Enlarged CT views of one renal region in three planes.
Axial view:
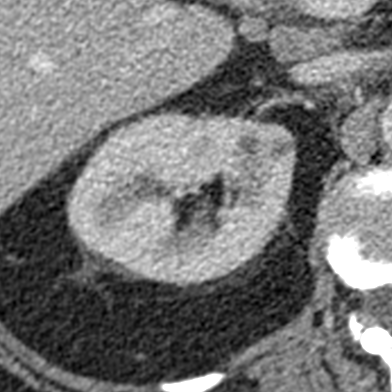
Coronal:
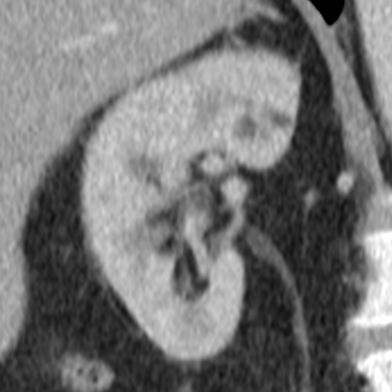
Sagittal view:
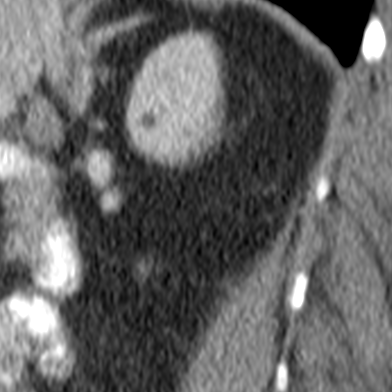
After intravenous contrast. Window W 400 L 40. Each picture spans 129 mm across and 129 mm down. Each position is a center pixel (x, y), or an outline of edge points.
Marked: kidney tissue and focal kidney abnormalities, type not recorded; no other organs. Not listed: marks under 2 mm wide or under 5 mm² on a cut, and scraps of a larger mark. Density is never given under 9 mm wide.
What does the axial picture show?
Right kidney tissue: outline (159, 115) (187, 115) (190, 116) (192, 120) (204, 120) (206, 116) (209, 115) (221, 115) (224, 116) (226, 120) (251, 120) (261, 124) (275, 124) (278, 125) (280, 129) (285, 129) (290, 135) (289, 140) (280, 138) (272, 144) (274, 155) (279, 160) (285, 161) (290, 157) (294, 158) (294, 178) (290, 187) (290, 194) (285, 206) (285, 212) (281, 214) (276, 230) (272, 232) (267, 240) (267, 244) (263, 246) (260, 253) (251, 258) (249, 262) (244, 265) (239, 265) (233, 272) (213, 276) (205, 283) (166, 283) (164, 281) (158, 281) (154, 276) (141, 276) (135, 272) (129, 271) (127, 267) (119, 265) (111, 258) (103, 258) (93, 249) (87, 247) (84, 242) (77, 237) (77, 232) (73, 228) (72, 214) (68, 212) (68, 205) (73, 200) (73, 193) (77, 180) (81, 178) (86, 166) (91, 163) (95, 153) (99, 151) (114, 134) (126, 131) (130, 129) (132, 125) (139, 122) (154, 120).
[{"finding": "lesion", "kidney": "right", "site": "anteromedial part", "size": "8 x 7 mm", "location": "center (250, 138)"},
{"finding": "lesion", "kidney": "right", "site": "medial part", "size": "8 x 7 mm", "location": "center (282, 149)"}]
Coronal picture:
Right kidney tissue: outline (220, 52) (272, 55) (288, 63) (298, 73) (299, 77) (297, 113) (294, 119) (275, 118) (273, 120) (273, 124) (275, 126) (292, 127) (292, 132) (287, 152) (269, 171) (253, 171) (221, 150) (209, 150) (197, 156) (190, 163) (187, 175) (179, 188) (161, 206) (154, 216) (155, 227) (160, 234) (163, 251) (173, 257) (175, 286) (186, 300) (191, 301) (203, 292) (208, 283) (203, 271) (203, 262) (214, 257) (230, 243) (238, 251) (244, 268) (243, 302) (233, 337) (215, 358) (199, 363) (181, 363) (178, 360) (171, 359) (141, 331) (128, 307) (104, 278) (94, 258) (89, 244) (82, 205) (84, 164) (89, 146) (98, 128) (114, 105) (130, 91) (143, 87) (156, 80) (164, 79) (210, 55).
[{"finding": "lesion", "kidney": "right", "site": "medial part", "size": "6 x 5 mm", "location": "center (248, 126)"},
{"finding": "lesion", "kidney": "right", "site": "medial part", "location": "center (282, 122)"}]
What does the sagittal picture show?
Right kidney tissue: outline (185, 35) (202, 36) (208, 40) (211, 46) (218, 65) (219, 103) (215, 111) (214, 131) (210, 143) (185, 163) (169, 165) (149, 159) (141, 154) (133, 144) (129, 128) (129, 109) (132, 91) (143, 65) (148, 61) (150, 56) (156, 52) (159, 46) (176, 37).
[{"finding": "lesion", "kidney": "right", "site": "anterior part", "location": "center (149, 122)"}]
Axial center (282, 149), coronal center (282, 122) and sagittal center (149, 122) show the same lesion: right kidney, medial part, at the junction of the interpolar region and upper pole, axial size 8 x 7 mm.